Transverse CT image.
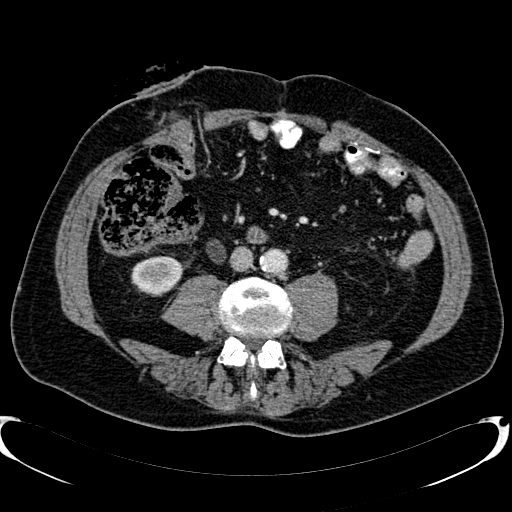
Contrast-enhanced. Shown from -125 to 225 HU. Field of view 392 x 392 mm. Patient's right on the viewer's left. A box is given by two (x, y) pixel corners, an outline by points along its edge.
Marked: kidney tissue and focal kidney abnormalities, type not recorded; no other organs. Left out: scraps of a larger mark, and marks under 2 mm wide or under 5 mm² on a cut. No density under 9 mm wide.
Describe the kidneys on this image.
Right kidney (130, 255)-(184, 297); the slice crosses its lower third. The left kidney ends at about this level.
No focal abnormality is recorded in the right kidney on this cut.